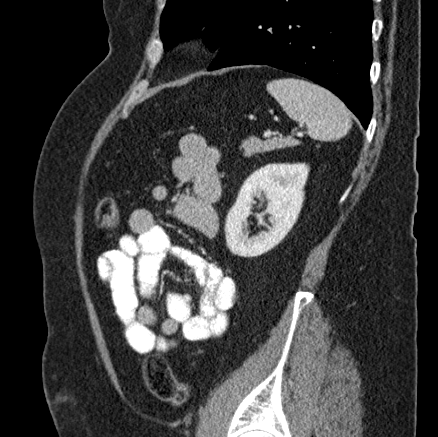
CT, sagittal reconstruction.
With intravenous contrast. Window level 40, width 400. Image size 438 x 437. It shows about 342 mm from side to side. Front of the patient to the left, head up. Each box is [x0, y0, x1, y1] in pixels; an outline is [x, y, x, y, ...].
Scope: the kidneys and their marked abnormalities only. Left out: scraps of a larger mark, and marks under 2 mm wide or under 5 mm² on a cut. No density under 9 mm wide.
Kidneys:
Left kidney tissue: outline [269, 164, 304, 164, 307, 166, 308, 176, 304, 190, 304, 201, 295, 224, 280, 243, 262, 255, 254, 258, 244, 258, 233, 254, 229, 249, 225, 234, 225, 223, 228, 213, 236, 201, 242, 185, 247, 178, 254, 172].